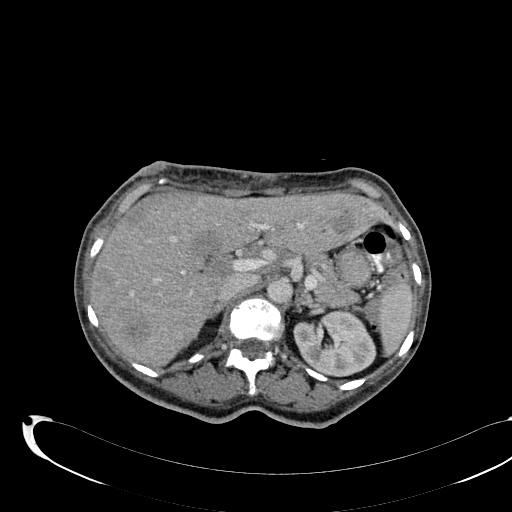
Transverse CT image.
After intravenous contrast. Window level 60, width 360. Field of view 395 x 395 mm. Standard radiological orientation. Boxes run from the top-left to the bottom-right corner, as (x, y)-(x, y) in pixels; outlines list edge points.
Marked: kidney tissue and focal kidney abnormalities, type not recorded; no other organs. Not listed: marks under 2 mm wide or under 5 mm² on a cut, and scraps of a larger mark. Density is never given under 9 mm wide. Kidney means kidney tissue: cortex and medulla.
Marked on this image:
The right kidney is not seen on this cut. Left kidney (292, 309)-(377, 377), at the level of its mid portion.